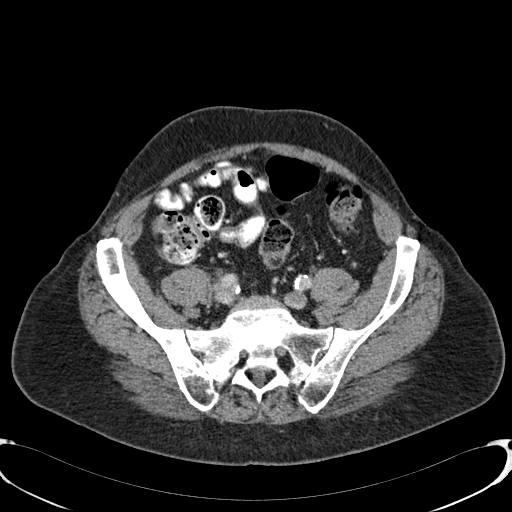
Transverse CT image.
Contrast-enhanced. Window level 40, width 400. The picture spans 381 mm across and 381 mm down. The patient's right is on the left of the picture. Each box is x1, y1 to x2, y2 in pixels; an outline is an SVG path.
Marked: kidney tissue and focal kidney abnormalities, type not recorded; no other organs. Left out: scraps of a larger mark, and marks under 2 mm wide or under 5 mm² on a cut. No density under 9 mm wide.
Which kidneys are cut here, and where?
No kidney is on this slice, which lies roughly 8 cm below the level of the kidneys.
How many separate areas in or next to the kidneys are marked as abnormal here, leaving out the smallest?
None.